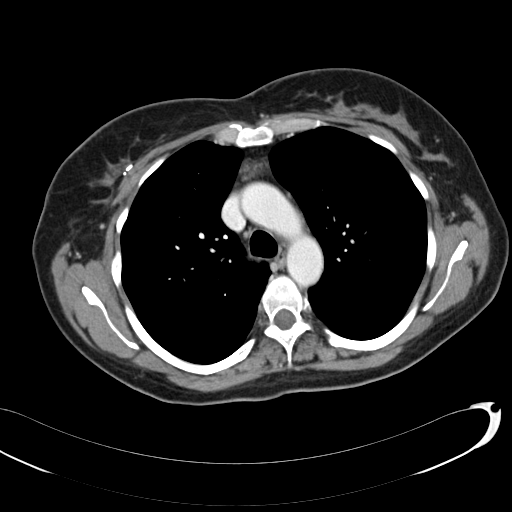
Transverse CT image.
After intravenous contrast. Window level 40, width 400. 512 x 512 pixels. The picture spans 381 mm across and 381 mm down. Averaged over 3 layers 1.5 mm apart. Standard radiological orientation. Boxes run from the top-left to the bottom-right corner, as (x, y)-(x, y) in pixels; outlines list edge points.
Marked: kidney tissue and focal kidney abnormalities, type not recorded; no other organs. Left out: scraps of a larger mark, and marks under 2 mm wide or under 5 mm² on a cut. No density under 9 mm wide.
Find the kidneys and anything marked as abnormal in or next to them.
The slice lies above the level of the kidneys, by about 19 cm; no kidney tissue is cut.